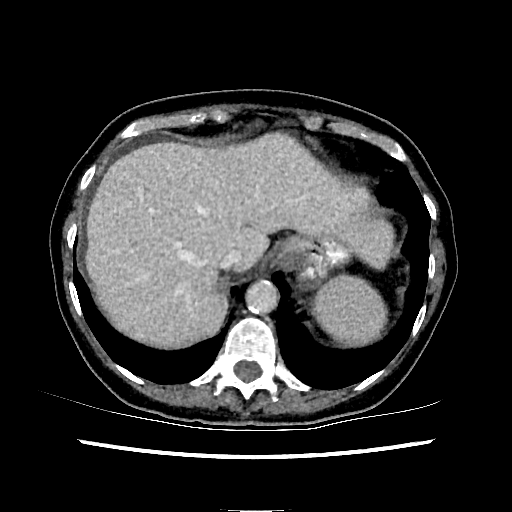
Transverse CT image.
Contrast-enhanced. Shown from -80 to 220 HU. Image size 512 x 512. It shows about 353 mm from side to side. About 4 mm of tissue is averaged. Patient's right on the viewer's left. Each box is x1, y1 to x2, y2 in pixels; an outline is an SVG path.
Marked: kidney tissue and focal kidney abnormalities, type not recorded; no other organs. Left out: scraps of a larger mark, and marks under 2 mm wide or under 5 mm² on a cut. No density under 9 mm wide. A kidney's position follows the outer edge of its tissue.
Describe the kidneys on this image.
The slice lies above the level of the kidneys, by roughly 3 cm; no kidney tissue is cut.